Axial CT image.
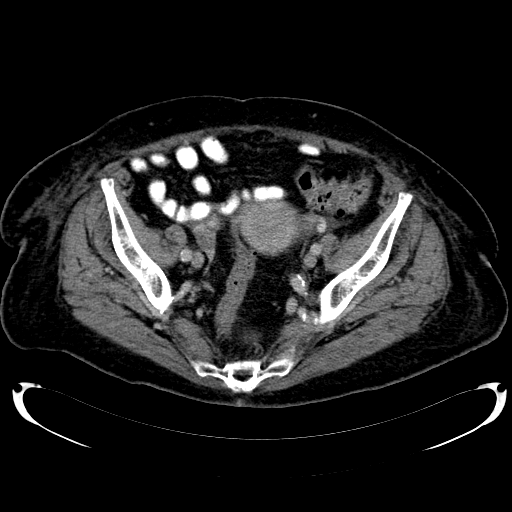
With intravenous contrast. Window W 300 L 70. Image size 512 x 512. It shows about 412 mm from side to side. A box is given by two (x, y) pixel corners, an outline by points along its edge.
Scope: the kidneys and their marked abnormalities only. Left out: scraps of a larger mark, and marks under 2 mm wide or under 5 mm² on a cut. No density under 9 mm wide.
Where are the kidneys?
The slice lies below the level of the kidneys, by roughly 10 cm; no kidney tissue is cut.
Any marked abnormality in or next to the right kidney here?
No.
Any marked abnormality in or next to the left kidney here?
No.